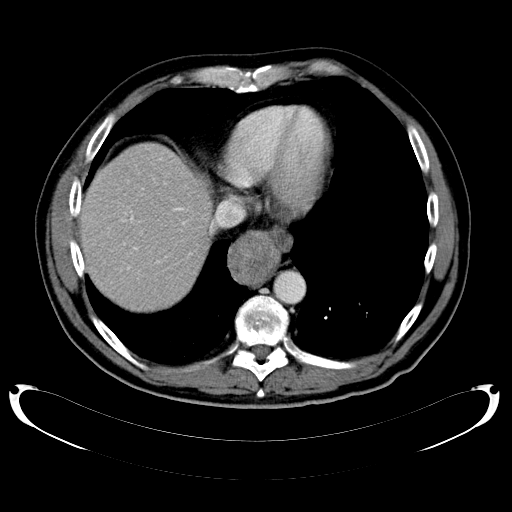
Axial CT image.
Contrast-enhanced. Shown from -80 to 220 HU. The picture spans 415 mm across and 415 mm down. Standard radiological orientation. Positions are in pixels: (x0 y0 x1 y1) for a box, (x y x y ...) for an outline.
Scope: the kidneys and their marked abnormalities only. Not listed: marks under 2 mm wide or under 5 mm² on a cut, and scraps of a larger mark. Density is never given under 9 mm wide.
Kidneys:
This slice is about 7 cm above the level of the kidneys and shows no kidney.